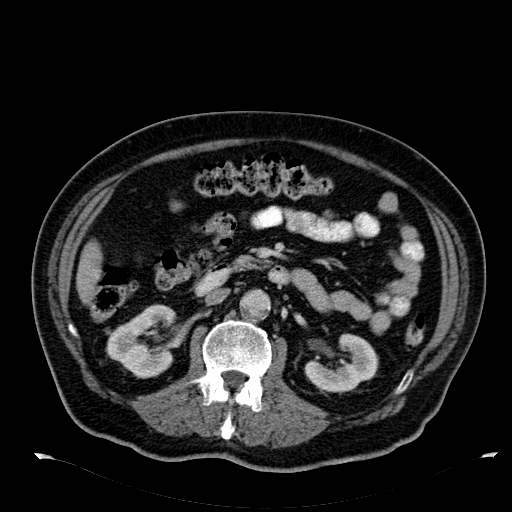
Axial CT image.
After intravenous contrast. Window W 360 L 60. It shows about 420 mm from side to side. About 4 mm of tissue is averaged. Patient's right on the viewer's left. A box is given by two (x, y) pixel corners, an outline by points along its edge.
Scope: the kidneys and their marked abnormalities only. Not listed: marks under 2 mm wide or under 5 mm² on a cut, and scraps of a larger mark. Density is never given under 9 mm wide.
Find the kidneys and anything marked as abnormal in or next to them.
Right kidney tissue: (105, 303)-(178, 380). Left kidney tissue: (303, 332)-(380, 395), cut through its mid portion.
No abnormality is recorded in either kidney on this cut.